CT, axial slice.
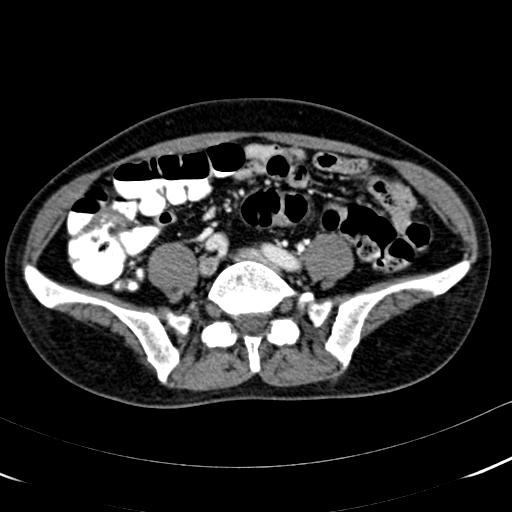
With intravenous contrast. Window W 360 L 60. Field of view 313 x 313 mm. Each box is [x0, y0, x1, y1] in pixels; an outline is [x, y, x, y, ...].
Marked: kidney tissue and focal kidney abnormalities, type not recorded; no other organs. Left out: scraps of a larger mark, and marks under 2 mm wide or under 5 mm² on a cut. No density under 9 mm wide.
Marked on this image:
The slice lies below the level of the kidneys, by about 6 cm; no kidney tissue is cut.